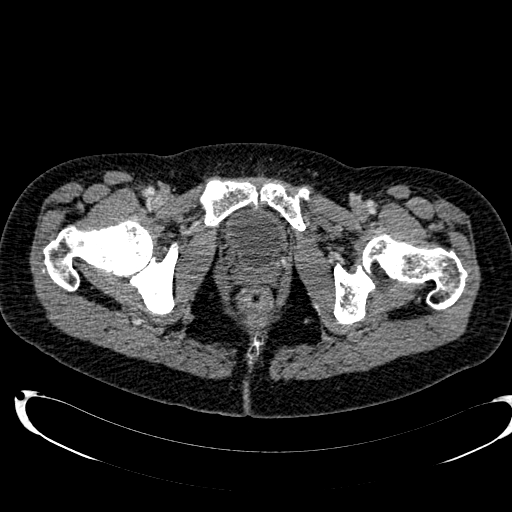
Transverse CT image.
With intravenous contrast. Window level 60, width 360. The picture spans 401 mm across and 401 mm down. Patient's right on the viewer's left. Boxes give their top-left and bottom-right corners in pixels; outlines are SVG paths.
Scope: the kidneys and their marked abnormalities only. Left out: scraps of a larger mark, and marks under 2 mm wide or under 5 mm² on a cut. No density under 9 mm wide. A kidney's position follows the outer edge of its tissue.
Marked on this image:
The slice lies below the level of the kidneys, by about 15 cm; no kidney tissue is cut.